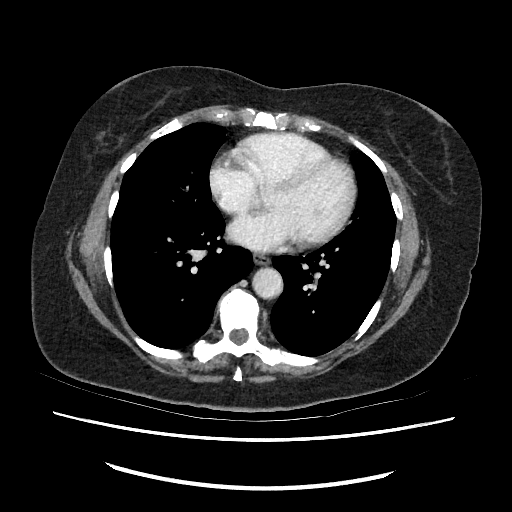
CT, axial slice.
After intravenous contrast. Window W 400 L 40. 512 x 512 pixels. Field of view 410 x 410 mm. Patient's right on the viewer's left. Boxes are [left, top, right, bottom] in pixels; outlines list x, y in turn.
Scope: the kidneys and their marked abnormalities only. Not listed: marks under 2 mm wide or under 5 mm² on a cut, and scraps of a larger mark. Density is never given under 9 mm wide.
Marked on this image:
This slice is roughly 9 cm above the level of the kidneys and shows no kidney.